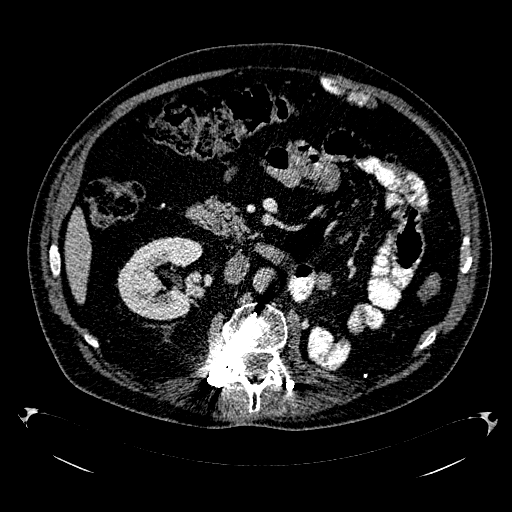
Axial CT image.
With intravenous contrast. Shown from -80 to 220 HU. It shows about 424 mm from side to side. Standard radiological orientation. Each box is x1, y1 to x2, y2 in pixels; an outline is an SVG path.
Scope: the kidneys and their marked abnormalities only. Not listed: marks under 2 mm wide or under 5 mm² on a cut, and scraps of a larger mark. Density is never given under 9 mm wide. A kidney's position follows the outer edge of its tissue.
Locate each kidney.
The right renal parenchyma is at x1=116 y1=235 x2=203 y2=321, at the level of its mid portion. The left kidney is absent.
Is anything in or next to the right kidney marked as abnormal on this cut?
No. The right kidney shows no marked focal lesion here.
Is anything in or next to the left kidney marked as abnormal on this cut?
No.